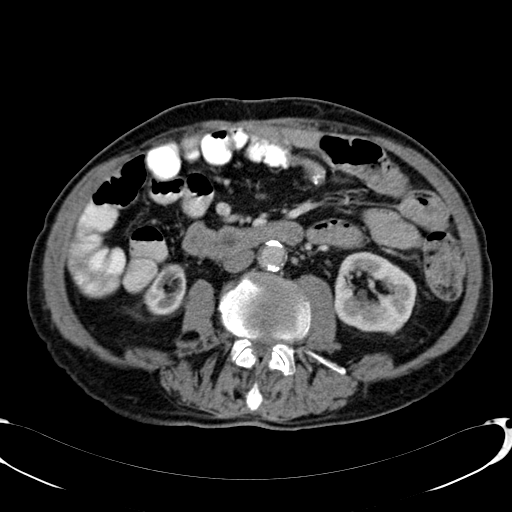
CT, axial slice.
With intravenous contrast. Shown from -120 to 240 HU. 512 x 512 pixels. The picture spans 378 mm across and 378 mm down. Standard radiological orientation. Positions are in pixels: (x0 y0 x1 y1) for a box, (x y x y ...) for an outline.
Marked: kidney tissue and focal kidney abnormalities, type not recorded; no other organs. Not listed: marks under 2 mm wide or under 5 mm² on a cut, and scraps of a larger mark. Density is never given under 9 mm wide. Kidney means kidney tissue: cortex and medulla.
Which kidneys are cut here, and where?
Right kidney tissue: outline (170 265 181 267 184 272 186 278 185 296 182 304 176 311 163 317 159 317 148 309 145 303 145 295 159 273 163 269 166 270), at the level of its lower third. Left kidney tissue: outline (360 252 374 253 375 255 381 256 384 259 390 261 392 264 396 265 407 275 409 275 416 284 416 301 414 302 412 314 410 315 408 321 397 332 368 332 367 330 362 330 356 328 355 326 345 324 337 316 335 306 335 287 337 276 339 275 340 265 348 256).
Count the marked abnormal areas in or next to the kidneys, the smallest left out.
One.
- Right renal focal abnormality, at (162 263 170 271); seen only at its margin on this cut.
The left kidney shows no marked focal abnormality here.